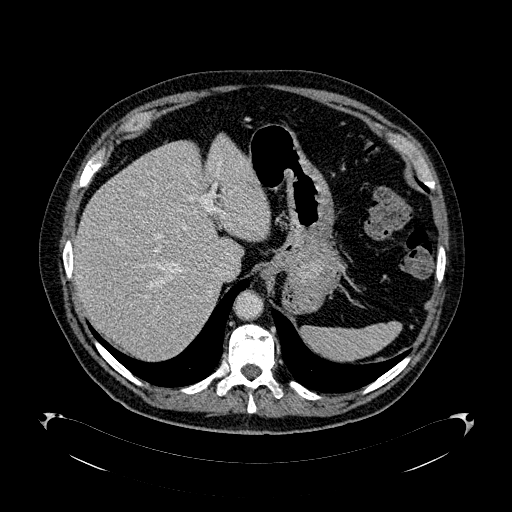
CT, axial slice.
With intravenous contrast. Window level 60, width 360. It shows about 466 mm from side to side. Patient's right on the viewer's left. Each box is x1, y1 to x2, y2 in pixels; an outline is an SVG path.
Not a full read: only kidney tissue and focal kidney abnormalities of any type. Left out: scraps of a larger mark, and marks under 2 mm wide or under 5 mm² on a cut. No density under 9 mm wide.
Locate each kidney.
No kidney is on this slice, which lies about 6 cm above the level of the kidneys.
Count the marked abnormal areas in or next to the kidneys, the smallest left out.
None.